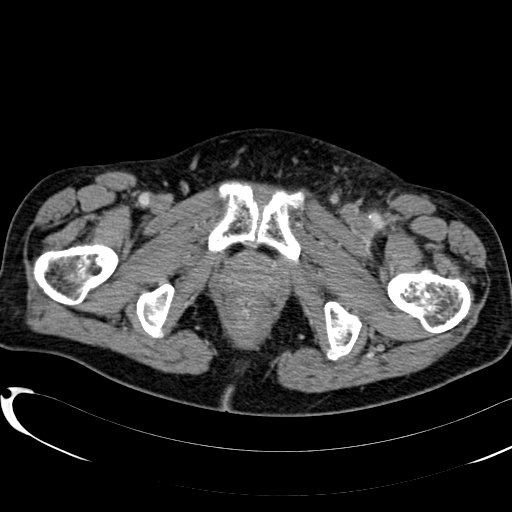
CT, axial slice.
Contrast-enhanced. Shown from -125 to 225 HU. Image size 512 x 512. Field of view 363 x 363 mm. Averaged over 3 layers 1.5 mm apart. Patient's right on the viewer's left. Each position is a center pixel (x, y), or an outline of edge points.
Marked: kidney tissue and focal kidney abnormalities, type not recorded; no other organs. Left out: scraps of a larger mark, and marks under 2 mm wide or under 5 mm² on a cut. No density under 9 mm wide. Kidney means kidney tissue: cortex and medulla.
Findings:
No kidney is on this slice, which lies about 15 cm below the level of the kidneys.